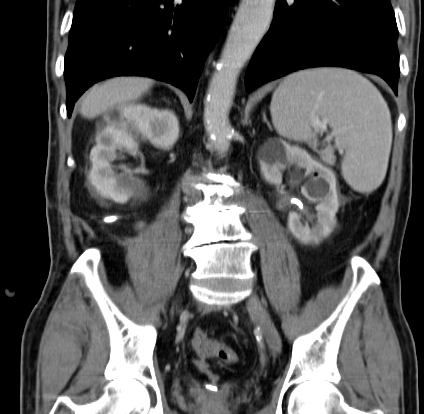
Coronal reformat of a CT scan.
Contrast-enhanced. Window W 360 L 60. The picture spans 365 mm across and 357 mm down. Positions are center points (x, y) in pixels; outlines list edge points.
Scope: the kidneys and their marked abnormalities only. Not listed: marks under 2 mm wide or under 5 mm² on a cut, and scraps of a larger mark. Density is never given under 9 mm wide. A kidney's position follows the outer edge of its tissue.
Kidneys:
Right kidney tissue: outline (134, 104) (144, 104) (152, 108) (169, 110) (178, 118) (180, 124) (180, 134) (178, 139) (171, 145) (158, 146) (152, 140) (140, 140) (134, 151) (123, 150) (119, 153) (118, 157) (113, 163) (112, 168) (115, 171) (120, 171) (120, 173) (122, 174) (121, 178) (123, 182) (126, 186) (130, 188) (133, 194) (133, 197) (126, 204) (118, 204) (111, 200) (105, 200) (98, 197) (96, 187) (92, 183) (89, 171) (89, 158) (92, 148) (97, 144) (95, 142) (97, 129) (103, 129) (108, 126) (108, 124) (104, 122) (102, 117) (104, 115) (108, 115) (113, 122) (119, 123) (121, 121) (120, 110) (123, 110) (128, 106). Left kidney tissue: outline (282, 139) (299, 148) (306, 150) (309, 155) (319, 163) (337, 172) (337, 192) (340, 199) (337, 211) (337, 225) (330, 237) (324, 240) (322, 242) (323, 244) (318, 247) (306, 246) (296, 242) (289, 230) (288, 213) (298, 213) (301, 221) (309, 227) (311, 227) (317, 221) (315, 208) (317, 203) (310, 202) (306, 198) (302, 190) (303, 185) (306, 186) (307, 193) (310, 197) (321, 199) (327, 195) (330, 187) (329, 184) (323, 178) (312, 179) (306, 176) (304, 174) (306, 170) (301, 169) (294, 164) (289, 165) (282, 172) (283, 179) (277, 186) (263, 180) (261, 177) (259, 161) (268, 166) (271, 166) (275, 163) (287, 159) (287, 154).
[{"finding": "focal lesion", "kidney": "right", "site": "lateral part", "size": "36 x 11 mm", "density": "attenuation near 30 HU, darker than the nearby kidney tissue (about 120 HU)", "location": "center (97, 189)"},
{"finding": "focal lesion", "kidney": "right", "size": "11 x 8 mm", "location": "center (101, 124)"},
{"finding": "focal lesion", "kidney": "right", "size": "12 x 8 mm", "location": "center (107, 139)"},
{"finding": "focal lesion", "kidney": "right", "notes": "only its edge is cut here", "location": "center (113, 115)"},
{"finding": "focal lesion", "kidney": "right", "site": "medial part", "size": "30 x 17 mm", "density": "average density 30 HU, hypodense to the adjacent parenchyma (75 HU)", "location": "outline (120, 172) (136, 172) (138, 174) (132, 174) (130, 175) (136, 178) (141, 178) (142, 179) (149, 189) (147, 196) (144, 199) (140, 200) (134, 197) (129, 188) (126, 187) (122, 182) (120, 178) (121, 175) (119, 174)"},
{"finding": "focal lesion", "kidney": "left", "site": "medial upper third", "size": "27 x 26 mm", "density": "attenuation near 0 HU, near water density", "location": "center (272, 151)"},
{"finding": "focal lesion", "kidney": "left", "size": "22 x 20 mm", "density": "attenuation near 10 HU, near water density, lower than the kidney tissue beside it (about 90 HU)", "location": "center (318, 188)"}]